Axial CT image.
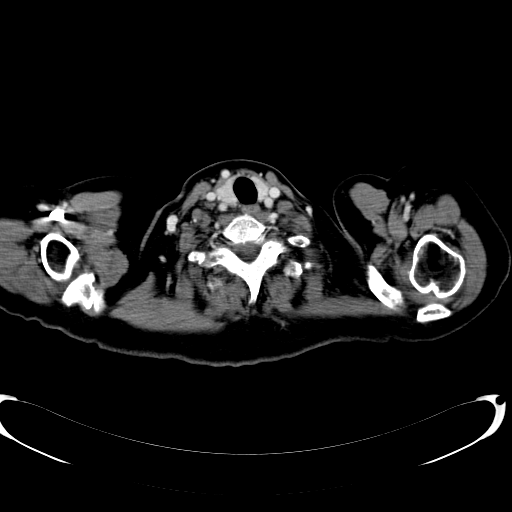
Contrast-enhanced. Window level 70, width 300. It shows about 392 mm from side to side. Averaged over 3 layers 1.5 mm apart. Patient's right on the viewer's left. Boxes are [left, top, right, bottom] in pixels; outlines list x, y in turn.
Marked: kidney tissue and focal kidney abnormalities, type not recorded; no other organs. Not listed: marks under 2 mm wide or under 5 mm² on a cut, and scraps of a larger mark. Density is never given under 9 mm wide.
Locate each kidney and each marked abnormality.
No kidney is on this slice, which lies about 27 cm above the level of the kidneys.